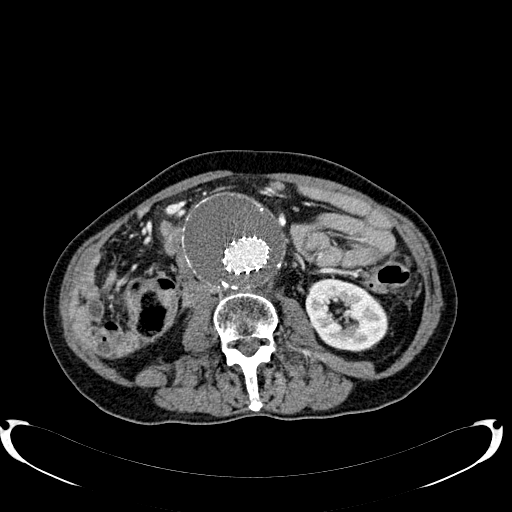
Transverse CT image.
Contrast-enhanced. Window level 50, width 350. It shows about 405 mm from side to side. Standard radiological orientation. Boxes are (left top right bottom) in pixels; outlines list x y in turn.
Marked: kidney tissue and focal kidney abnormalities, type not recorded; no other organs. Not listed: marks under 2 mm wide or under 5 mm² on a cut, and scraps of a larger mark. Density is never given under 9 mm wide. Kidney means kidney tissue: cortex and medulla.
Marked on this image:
The right renal fossa holds no kidney. Left kidney (304 277 390 353).
The left kidney shows no marked lesion here.